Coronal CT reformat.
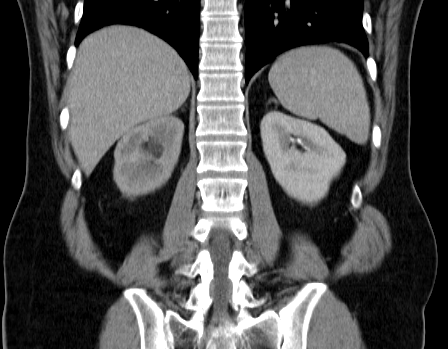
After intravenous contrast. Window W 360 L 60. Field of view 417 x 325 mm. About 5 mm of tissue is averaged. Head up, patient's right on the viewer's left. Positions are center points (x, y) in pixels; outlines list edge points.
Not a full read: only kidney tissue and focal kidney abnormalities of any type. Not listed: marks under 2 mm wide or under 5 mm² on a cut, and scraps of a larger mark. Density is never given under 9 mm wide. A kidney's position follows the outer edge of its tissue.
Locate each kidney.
Right kidney tissue: outline (168, 114) (172, 114) (179, 119) (182, 122) (183, 126) (182, 145) (173, 171) (165, 183) (151, 193) (125, 193) (123, 189) (117, 185) (115, 179) (115, 150) (122, 139) (121, 137) (123, 137) (132, 129) (145, 122) (159, 116). Left kidney tissue: outline (271, 111) (278, 111) (280, 113) (284, 113) (290, 116) (293, 119) (301, 119) (303, 121) (308, 121) (315, 124) (323, 129) (337, 143) (344, 153) (345, 163) (341, 171) (331, 184) (323, 198) (317, 203) (308, 204) (294, 198) (283, 189) (273, 173) (264, 151) (261, 135) (262, 120) (266, 113) (269, 113).
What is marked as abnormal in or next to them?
No focal lesion is recorded in either kidney on this cut.